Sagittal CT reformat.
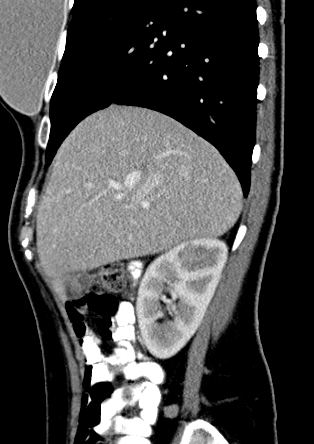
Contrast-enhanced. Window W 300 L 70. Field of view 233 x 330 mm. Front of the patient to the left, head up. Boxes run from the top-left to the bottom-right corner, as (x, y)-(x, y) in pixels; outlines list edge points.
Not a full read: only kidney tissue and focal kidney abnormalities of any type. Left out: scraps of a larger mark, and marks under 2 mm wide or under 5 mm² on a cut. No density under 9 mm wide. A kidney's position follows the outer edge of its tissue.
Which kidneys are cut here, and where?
The right renal parenchyma is at (135, 236)-(230, 361).
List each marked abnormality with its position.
20 x 12 mm focal abnormality of the right kidney, outline (191, 243) (197, 247) (199, 247) (199, 261) (197, 269) (195, 270) (189, 270) (187, 268) (187, 266) (184, 263) (184, 258) (183, 257) (183, 247) (184, 245); attenuation near 85 HU, lower than the kidney tissue beside it (about 130 HU).